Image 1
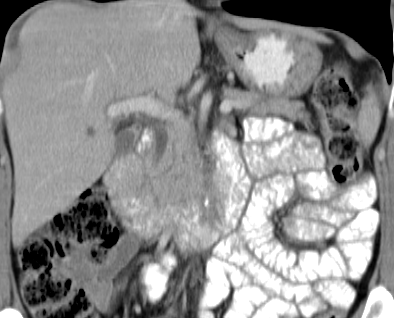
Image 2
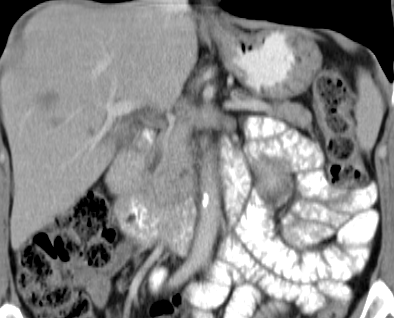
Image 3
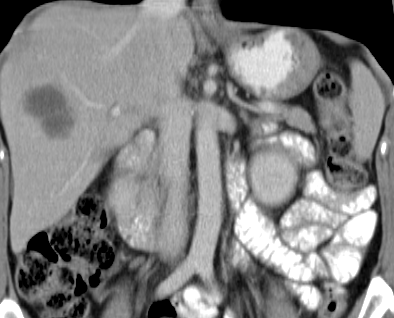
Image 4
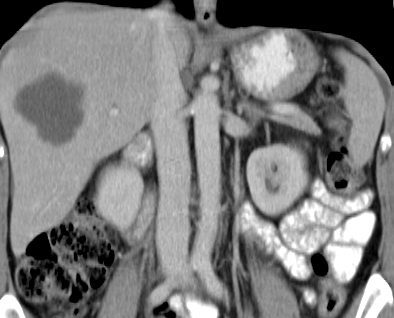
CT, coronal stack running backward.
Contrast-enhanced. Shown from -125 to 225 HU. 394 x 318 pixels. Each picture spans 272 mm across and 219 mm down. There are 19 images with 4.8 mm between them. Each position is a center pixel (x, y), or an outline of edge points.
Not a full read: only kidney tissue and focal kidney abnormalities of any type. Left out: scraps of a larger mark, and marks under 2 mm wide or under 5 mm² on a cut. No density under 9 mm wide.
Left kidney: first seen on image 2. The right kidney comes into view on image 3. On image 4, right kidney center (119, 196) and left kidney center (276, 180). Images 1 to 4: no abnormality recorded.
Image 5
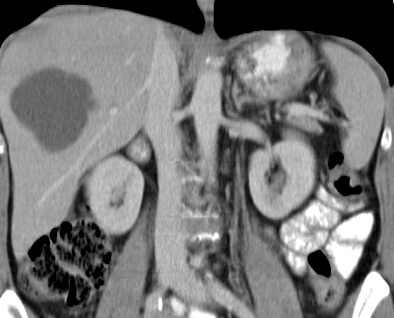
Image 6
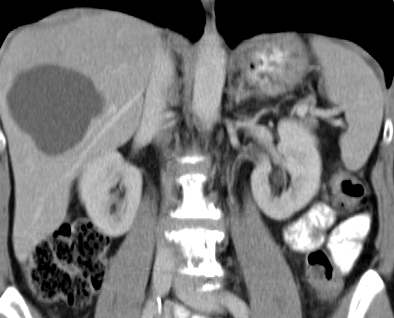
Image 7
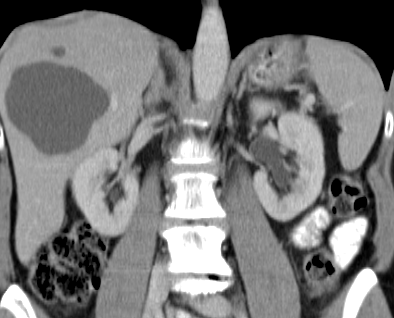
On image 6, right kidney center (110, 194) and left kidney center (286, 169). Images 5 to 7: no abnormality recorded.
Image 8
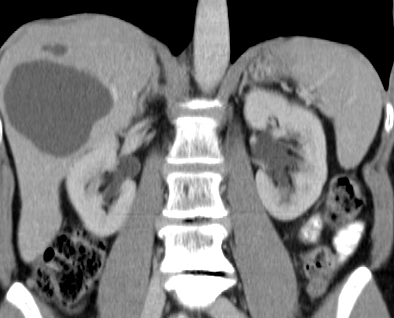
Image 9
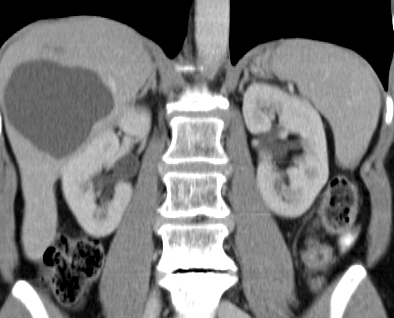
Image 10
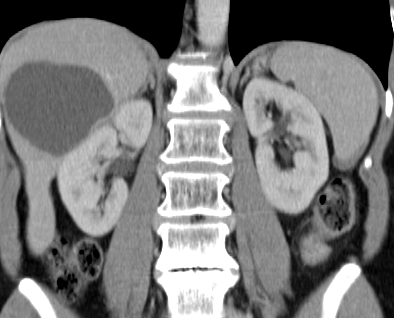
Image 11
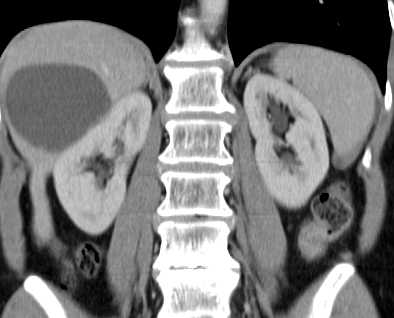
On image 9, left kidney center (286, 151). Images 8 to 11: no abnormality recorded.
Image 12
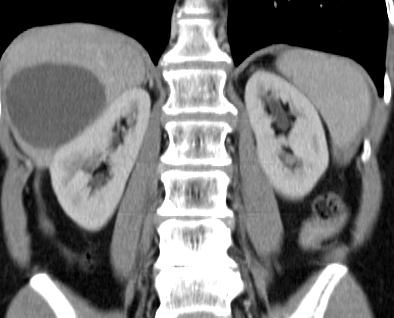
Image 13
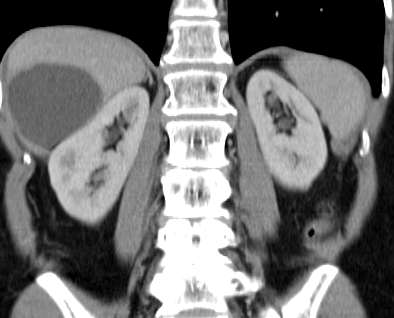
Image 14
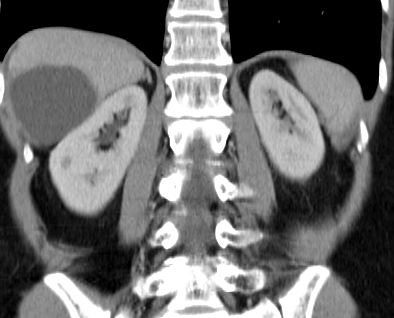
Image 12: right kidney center (100, 159) and left kidney center (287, 135).
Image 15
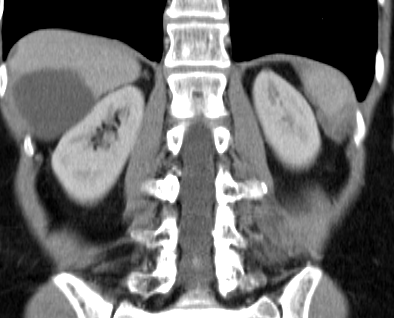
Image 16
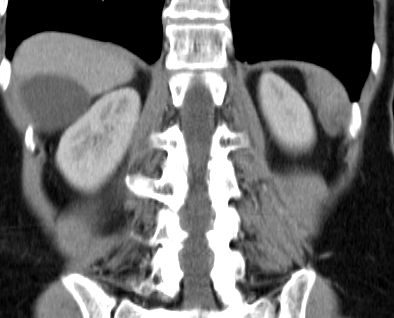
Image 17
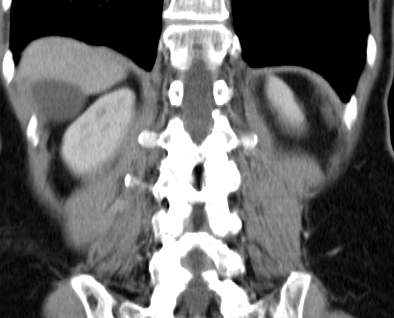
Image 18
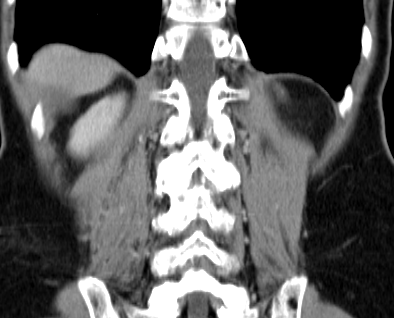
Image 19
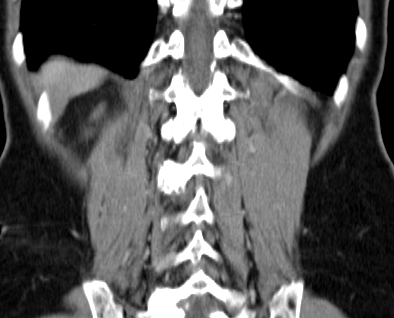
On image 18, right kidney center (97, 126). Abnormality of the left kidney, upper pole, 6 by 4 mm, seen from image 15 to 16; on image 15 it is at center (266, 70). Left kidney: last seen on image 17. The right kidney ends on image 18.
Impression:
Right kidney: about 11.5 cm long, about 160 mL of kidney tissue, no marked abnormalities.
The left kidney measures about 11.5 cm from pole to pole (tissue volume about 150 mL), with one marked abnormality.